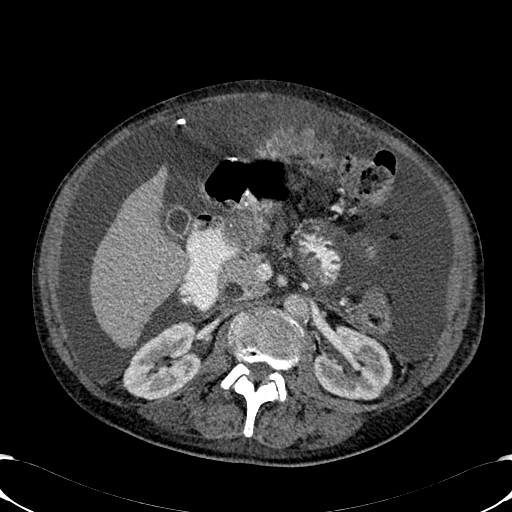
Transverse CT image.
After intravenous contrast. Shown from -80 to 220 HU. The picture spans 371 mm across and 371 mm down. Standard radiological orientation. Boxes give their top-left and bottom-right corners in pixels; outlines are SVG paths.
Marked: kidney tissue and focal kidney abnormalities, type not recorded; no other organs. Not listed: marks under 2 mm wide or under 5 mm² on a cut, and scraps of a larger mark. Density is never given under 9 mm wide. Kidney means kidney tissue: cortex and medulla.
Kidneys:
Right kidney tissue: x1=121 y1=321 x2=202 y2=401, at the level of its middle third. Left kidney x1=313 y1=322 x2=394 y2=401, cut through its middle third.
No focal abnormality is recorded in either kidney on this cut.